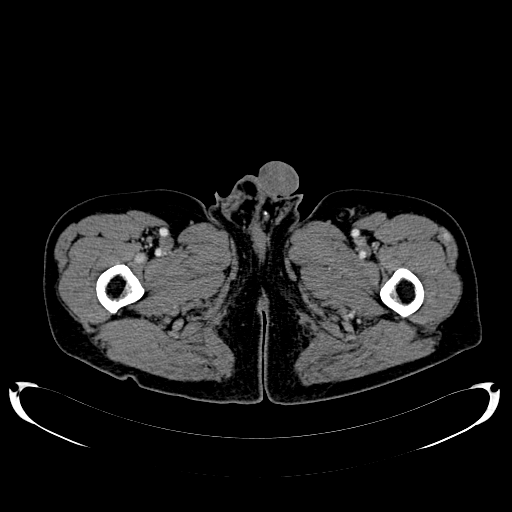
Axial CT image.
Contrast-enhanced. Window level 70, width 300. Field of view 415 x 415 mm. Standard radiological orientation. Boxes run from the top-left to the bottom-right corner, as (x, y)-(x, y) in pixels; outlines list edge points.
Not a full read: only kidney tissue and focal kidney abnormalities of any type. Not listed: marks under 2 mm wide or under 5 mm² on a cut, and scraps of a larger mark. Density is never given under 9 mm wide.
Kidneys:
This slice is roughly 27 cm below the level of the kidneys and shows no kidney.